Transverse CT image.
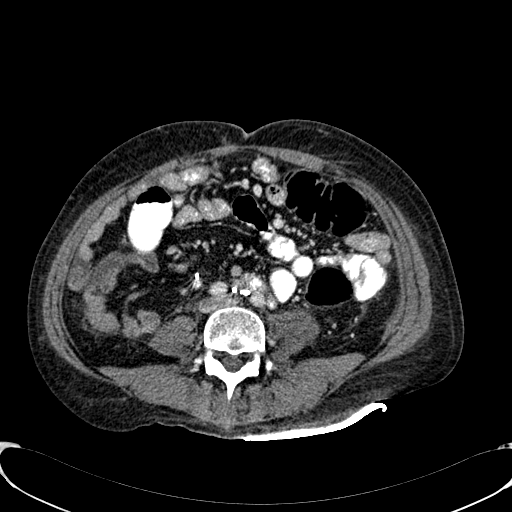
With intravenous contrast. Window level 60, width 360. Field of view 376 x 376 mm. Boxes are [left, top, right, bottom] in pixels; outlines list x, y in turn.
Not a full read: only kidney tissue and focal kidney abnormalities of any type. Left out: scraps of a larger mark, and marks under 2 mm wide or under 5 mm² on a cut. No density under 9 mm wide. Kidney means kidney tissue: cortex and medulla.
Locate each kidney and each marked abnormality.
This slice is less than 3 cm below the level of the kidneys and shows no kidney.